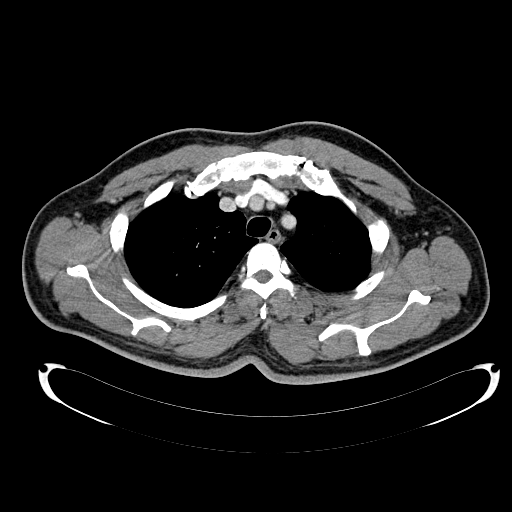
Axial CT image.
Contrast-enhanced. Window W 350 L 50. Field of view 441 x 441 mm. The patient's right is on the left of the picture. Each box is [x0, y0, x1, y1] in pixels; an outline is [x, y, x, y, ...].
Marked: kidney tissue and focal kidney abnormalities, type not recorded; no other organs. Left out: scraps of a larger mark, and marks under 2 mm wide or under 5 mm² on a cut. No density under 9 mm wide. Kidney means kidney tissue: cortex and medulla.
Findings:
This slice is about 20 cm above the level of the kidneys and shows no kidney.